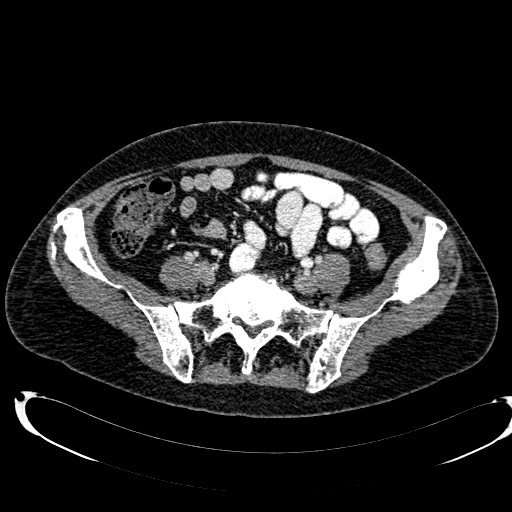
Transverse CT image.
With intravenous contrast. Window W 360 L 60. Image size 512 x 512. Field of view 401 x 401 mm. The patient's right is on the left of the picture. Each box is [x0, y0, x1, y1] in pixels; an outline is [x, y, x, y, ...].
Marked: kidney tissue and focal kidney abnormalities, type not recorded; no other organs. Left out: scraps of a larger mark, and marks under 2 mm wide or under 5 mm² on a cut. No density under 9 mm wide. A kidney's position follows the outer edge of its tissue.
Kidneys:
The slice lies below the level of the kidneys, by roughly 3 cm; no kidney tissue is cut.